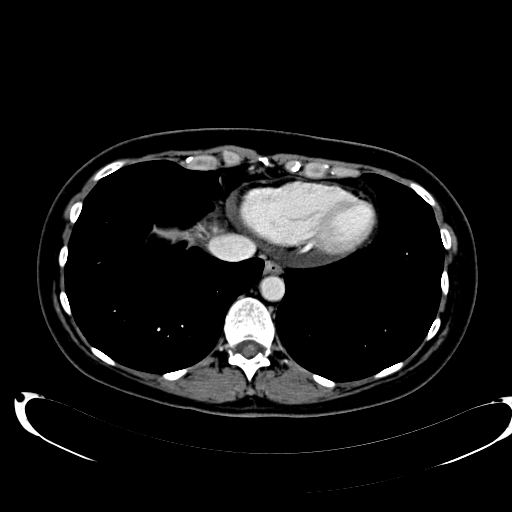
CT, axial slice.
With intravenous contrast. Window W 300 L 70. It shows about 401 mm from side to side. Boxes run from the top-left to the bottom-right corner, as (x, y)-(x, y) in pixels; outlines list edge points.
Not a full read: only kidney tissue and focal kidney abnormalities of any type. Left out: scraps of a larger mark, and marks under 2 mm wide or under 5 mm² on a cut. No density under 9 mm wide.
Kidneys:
No kidney is on this slice, which lies roughly 5 cm above the level of the kidneys.